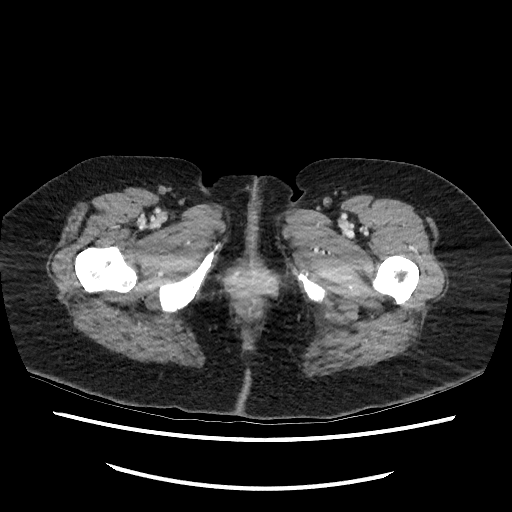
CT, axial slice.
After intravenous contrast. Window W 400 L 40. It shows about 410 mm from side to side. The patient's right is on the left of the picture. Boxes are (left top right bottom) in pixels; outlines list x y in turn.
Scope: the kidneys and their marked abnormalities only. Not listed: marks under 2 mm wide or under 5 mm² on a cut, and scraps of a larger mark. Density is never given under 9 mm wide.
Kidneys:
The slice lies below the level of the kidneys, by roughly 19 cm; no kidney tissue is cut.